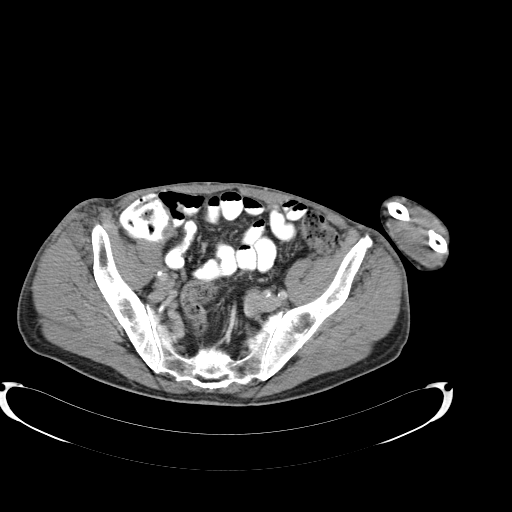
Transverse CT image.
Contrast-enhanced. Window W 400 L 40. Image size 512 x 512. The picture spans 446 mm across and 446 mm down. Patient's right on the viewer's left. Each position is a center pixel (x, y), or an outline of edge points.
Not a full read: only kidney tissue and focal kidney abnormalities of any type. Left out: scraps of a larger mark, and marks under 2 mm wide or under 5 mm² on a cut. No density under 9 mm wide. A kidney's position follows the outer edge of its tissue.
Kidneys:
The slice lies below the level of the kidneys, by roughly 9 cm; no kidney tissue is cut.